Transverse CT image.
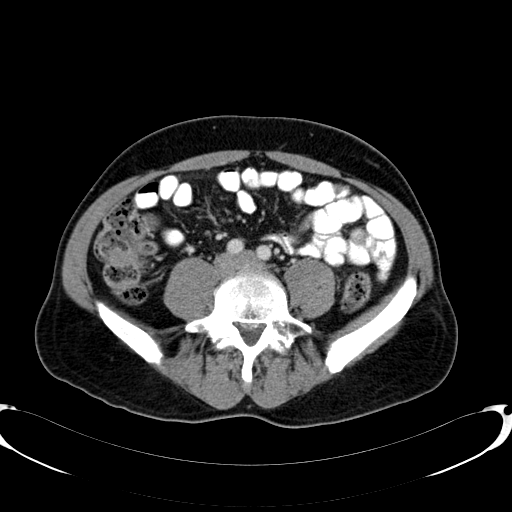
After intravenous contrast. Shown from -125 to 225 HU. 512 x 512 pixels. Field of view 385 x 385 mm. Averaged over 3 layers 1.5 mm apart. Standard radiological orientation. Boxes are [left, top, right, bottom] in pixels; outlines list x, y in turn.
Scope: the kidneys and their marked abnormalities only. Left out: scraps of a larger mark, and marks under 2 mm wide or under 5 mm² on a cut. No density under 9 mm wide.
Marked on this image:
No kidney is on this slice, which lies roughly 3 cm below the level of the kidneys.